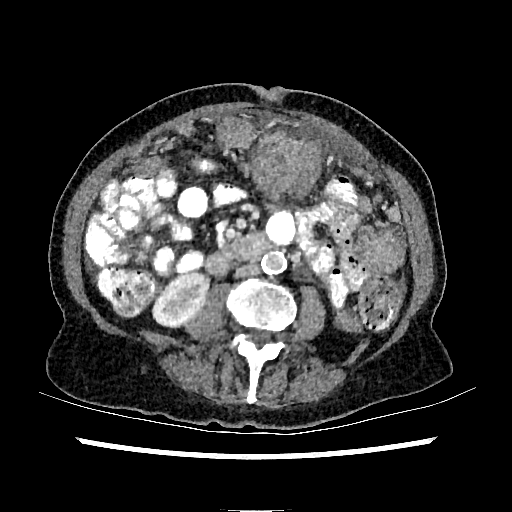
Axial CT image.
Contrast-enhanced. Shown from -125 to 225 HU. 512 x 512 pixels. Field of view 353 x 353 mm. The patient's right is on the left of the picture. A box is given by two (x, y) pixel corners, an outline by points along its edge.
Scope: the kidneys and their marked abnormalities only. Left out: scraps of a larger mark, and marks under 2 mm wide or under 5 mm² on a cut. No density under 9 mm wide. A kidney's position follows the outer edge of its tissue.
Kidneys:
Right kidney tissue: outline (187, 275) (200, 275) (207, 279) (208, 290) (205, 302) (191, 318) (179, 326) (165, 326) (159, 323) (156, 320) (155, 315) (156, 301) (161, 293) (170, 284) (179, 277), at the level of its lower third. The left kidney is not seen on this cut.
No focal lesion is recorded in the right kidney on this cut.